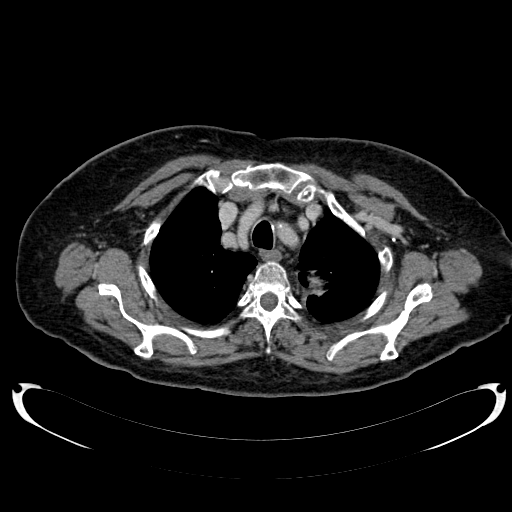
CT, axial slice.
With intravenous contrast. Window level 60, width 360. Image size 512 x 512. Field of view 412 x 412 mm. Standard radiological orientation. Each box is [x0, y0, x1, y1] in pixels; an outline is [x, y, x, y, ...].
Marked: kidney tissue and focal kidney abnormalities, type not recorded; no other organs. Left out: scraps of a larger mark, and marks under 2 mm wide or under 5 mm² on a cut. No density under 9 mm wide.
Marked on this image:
This slice is about 22 cm above the level of the kidneys and shows no kidney.